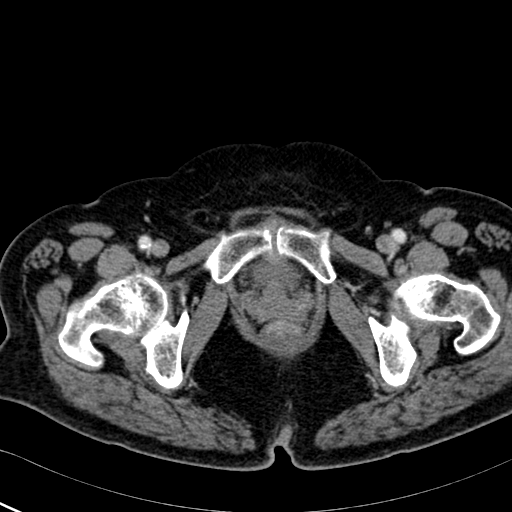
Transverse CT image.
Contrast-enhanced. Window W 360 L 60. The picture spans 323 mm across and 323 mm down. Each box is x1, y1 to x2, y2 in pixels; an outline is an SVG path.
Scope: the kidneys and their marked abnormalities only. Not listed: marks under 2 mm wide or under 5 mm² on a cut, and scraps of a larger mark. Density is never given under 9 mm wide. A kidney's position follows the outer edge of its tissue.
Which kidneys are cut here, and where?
No kidney is on this slice, which lies about 18 cm below the level of the kidneys.
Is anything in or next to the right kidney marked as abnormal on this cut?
No.
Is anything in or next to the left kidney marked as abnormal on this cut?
No.